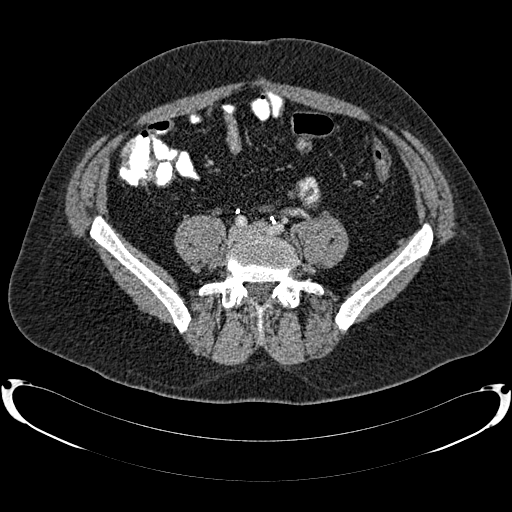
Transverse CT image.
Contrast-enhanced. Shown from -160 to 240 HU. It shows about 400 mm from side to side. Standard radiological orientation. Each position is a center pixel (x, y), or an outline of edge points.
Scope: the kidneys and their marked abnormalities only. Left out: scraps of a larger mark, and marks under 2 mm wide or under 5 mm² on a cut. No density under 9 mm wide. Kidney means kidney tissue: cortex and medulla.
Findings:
No kidney is on this slice, which lies roughly 6 cm below the level of the kidneys.